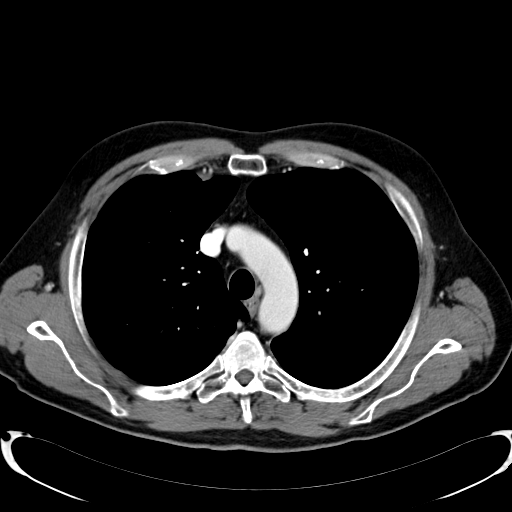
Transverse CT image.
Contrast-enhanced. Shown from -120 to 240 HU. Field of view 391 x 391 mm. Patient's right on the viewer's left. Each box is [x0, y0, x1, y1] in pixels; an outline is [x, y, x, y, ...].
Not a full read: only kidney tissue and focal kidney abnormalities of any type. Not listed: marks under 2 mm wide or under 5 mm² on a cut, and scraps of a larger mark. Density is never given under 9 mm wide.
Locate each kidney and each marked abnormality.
No kidney is on this slice, which lies roughly 23 cm above the level of the kidney.